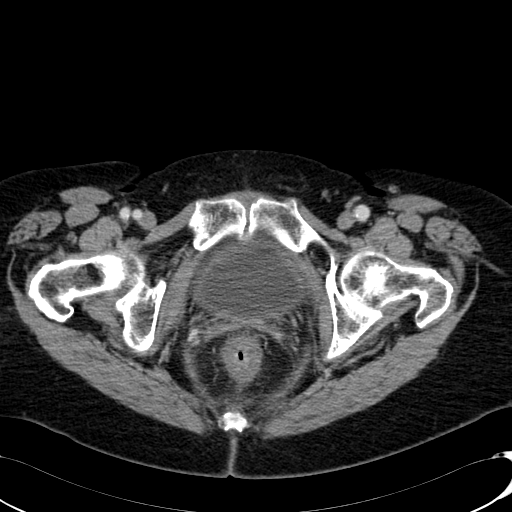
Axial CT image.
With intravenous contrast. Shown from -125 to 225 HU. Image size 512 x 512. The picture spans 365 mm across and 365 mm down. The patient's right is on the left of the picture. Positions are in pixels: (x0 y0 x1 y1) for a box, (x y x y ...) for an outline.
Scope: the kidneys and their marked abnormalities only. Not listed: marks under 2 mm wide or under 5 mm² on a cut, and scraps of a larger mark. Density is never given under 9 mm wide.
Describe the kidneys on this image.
This slice is roughly 15 cm below the level of the kidneys and shows no kidney.